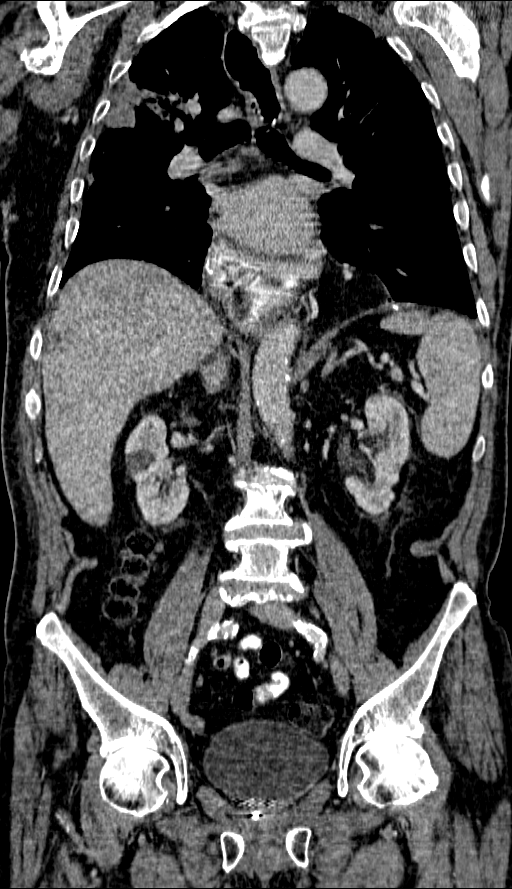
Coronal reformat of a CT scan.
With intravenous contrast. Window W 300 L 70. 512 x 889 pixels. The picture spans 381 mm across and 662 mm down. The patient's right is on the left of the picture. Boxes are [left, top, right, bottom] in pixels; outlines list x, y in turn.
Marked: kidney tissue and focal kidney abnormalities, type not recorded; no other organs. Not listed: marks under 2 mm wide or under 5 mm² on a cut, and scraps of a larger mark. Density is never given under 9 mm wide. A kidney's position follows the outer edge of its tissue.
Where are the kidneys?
Right kidney tissue: outline [145, 415, 158, 415, 164, 421, 164, 426, 166, 429, 165, 442, 169, 452, 167, 458, 173, 464, 173, 468, 177, 472, 180, 472, 185, 476, 185, 479, 189, 484, 190, 492, 188, 495, 185, 508, 171, 524, 157, 524, 155, 526, 151, 526, 144, 520, 144, 517, 139, 508, 138, 501, 136, 498, 136, 481, 132, 472, 140, 472, 142, 470, 145, 470, 152, 462, 153, 457, 146, 452, 136, 452, 127, 456, 124, 449, 131, 431, 138, 424, 139, 420]. Left kidney [344, 391, 413, 516].
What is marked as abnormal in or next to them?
- Focal abnormality of the right kidney, lateral part, 20 by 15 mm, outline [135, 452, 147, 452, 153, 456, 152, 463, 146, 470, 143, 470, 141, 472, 133, 472, 128, 468, 127, 458, 128, 456]; about 25 HU inside, hypodense to the adjacent parenchyma (110 HU).
The left kidney shows no marked focal abnormality here.